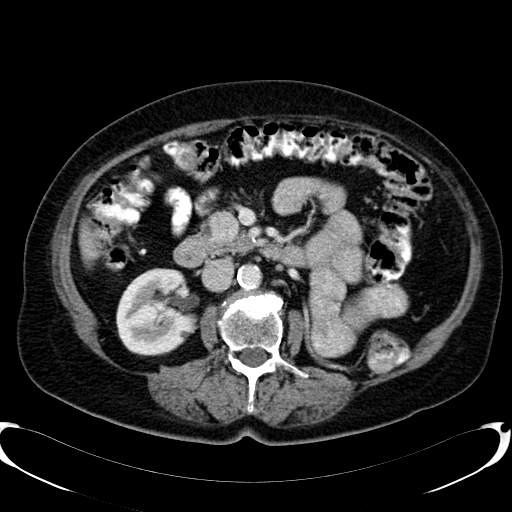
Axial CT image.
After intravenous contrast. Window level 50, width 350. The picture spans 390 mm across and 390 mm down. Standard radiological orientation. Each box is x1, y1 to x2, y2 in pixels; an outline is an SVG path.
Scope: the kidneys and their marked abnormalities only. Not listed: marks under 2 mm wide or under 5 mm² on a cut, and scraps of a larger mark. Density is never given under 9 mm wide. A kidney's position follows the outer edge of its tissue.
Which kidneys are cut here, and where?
Right kidney tissue: outline M154 269L176 270L177 272L181 273V275L184 277V284L178 286L171 293L165 294L160 290H157L155 292L154 305L158 307V314L160 318V322H156L155 323L160 326L167 317V310H173L179 312L182 315L193 314L196 316V327L190 333L184 330L181 331L180 336L184 338V341L179 347L173 349L172 351L158 354L134 353L126 347L121 337L119 336L116 319L118 306L119 302L121 301L123 293L133 283V281L136 280L142 274Z; the slice crosses its mid portion. The left kidney is absent.
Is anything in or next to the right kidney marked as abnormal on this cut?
Yes. 0.8 x 0.6 cm focal lesion of the right kidney, posteromedial part, at x1=179 y1=329 x2=190 y2=340.
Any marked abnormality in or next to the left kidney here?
No.